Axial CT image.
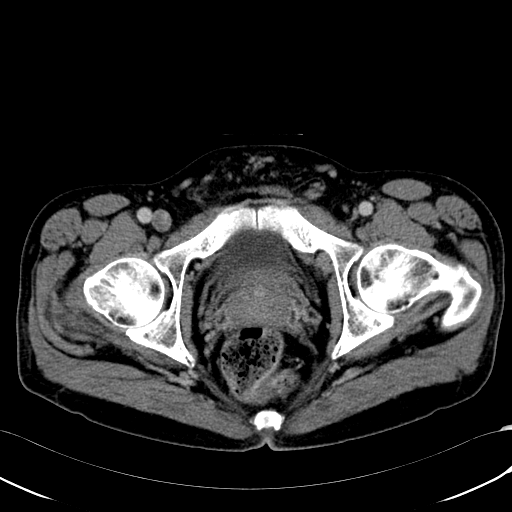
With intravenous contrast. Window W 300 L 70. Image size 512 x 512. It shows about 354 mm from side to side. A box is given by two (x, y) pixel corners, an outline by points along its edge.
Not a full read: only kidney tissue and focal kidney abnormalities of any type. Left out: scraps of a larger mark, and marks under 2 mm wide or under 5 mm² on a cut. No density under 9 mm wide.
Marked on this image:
No kidney is on this slice, which lies about 18 cm below the level of the kidneys.